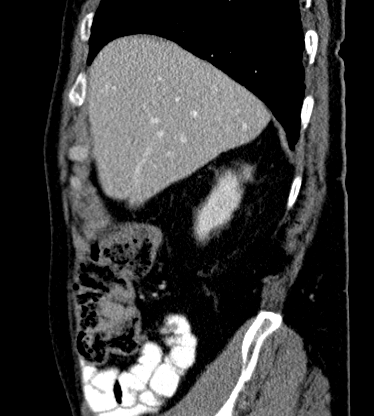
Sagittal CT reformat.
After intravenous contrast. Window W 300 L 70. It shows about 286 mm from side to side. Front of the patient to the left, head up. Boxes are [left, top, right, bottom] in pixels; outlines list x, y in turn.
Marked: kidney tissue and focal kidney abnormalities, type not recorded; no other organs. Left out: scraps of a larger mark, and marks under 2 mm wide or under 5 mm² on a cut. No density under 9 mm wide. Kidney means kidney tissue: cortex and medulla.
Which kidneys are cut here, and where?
Right kidney [194, 171, 243, 240].
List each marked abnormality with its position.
No lesion is recorded in the right kidney on this cut.